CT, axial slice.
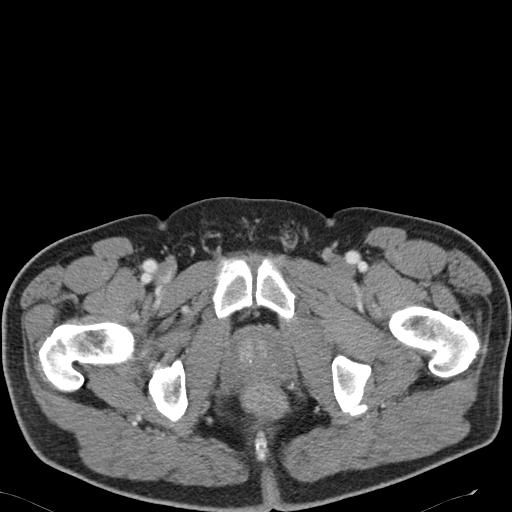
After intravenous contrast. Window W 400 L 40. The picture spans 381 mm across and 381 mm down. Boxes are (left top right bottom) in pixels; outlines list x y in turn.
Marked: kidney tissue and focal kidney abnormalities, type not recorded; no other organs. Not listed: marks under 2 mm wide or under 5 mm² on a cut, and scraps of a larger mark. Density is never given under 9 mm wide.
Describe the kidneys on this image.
The slice lies below the level of the kidneys, by roughly 23 cm; no kidney tissue is cut.